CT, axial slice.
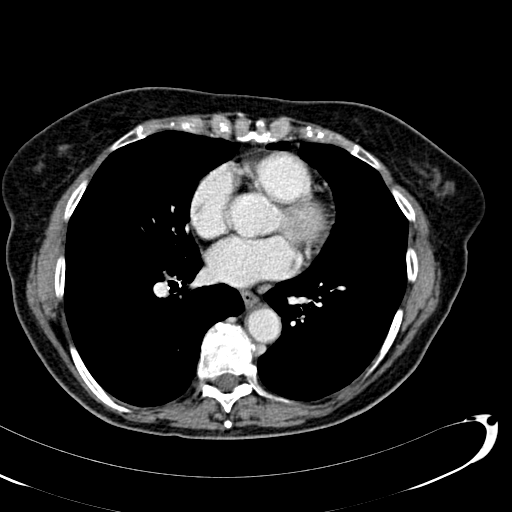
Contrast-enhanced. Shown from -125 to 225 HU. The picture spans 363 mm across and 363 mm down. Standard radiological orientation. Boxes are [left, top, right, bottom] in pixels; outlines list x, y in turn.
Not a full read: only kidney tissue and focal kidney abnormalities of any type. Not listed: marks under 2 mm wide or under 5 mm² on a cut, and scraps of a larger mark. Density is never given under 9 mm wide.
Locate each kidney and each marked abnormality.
The slice lies above the level of the kidneys, by roughly 10 cm; no kidney tissue is cut.